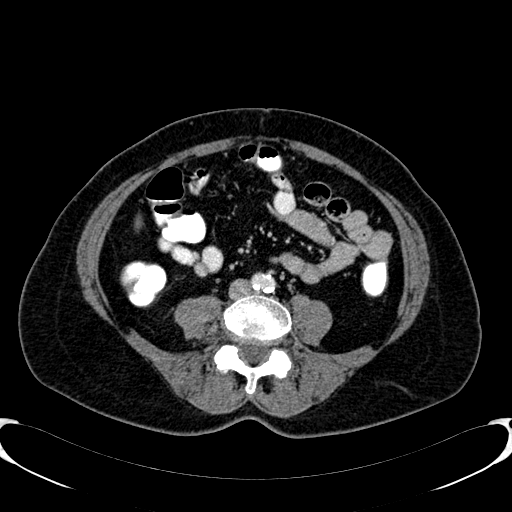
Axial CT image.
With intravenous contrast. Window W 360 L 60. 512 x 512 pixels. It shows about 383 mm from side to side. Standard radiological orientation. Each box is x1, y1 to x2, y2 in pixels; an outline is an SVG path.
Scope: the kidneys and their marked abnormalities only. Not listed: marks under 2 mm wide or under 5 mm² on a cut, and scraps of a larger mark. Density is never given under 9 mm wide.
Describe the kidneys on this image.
No kidney is on this slice, which lies less than 3 cm below the level of the kidneys.